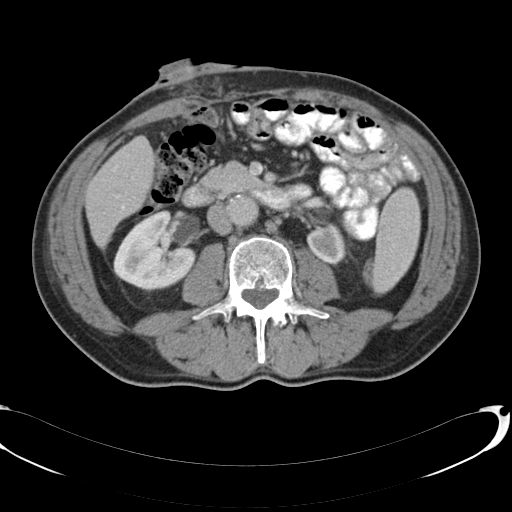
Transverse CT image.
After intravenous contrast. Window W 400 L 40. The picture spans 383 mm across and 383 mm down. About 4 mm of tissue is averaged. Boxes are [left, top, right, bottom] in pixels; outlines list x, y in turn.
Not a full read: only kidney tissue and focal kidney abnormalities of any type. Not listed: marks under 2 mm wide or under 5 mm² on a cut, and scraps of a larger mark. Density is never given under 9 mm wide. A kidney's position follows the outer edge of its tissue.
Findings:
Right kidney [112, 209, 197, 292]; the slice crosses its interpolar region. The left renal parenchyma is at [305, 223, 347, 265], cut through its upper pole.
No focal lesion is recorded in either kidney on this cut.